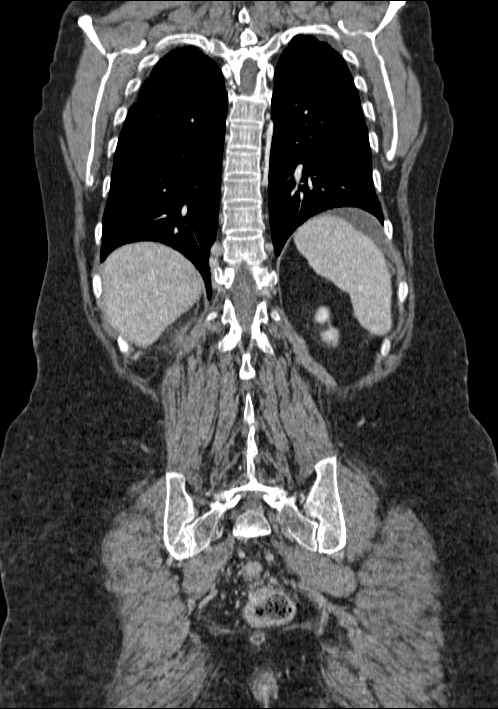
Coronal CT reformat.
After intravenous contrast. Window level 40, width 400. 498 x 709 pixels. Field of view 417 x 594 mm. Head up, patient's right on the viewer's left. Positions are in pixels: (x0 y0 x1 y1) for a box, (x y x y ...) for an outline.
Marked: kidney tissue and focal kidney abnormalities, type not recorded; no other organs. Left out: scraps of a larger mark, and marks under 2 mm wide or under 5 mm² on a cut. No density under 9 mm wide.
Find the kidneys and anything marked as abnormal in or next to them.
The right kidney is not seen on this cut. Left kidney tissue: in two parts, outline (320 308 325 308 330 313 330 320 323 324 320 324 317 321 317 313) and outline (329 327 333 327 338 333 338 339 336 344 332 344 330 342 326 342 323 338 324 331 326 331).
No focal lesion is recorded in the left kidney on this cut.